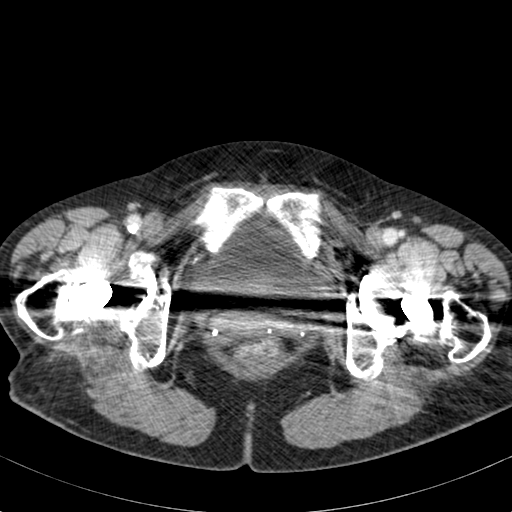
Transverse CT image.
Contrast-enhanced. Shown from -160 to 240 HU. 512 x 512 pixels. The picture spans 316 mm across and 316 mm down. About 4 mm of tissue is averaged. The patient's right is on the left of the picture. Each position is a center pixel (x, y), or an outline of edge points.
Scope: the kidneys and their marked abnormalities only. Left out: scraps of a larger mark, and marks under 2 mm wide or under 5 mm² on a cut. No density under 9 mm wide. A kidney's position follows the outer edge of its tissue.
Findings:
This slice is about 19 cm below the level of the kidneys and shows no kidney.